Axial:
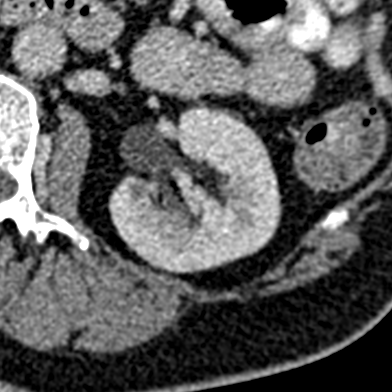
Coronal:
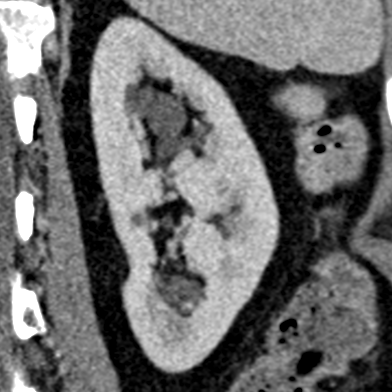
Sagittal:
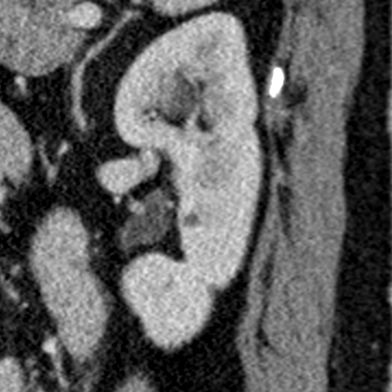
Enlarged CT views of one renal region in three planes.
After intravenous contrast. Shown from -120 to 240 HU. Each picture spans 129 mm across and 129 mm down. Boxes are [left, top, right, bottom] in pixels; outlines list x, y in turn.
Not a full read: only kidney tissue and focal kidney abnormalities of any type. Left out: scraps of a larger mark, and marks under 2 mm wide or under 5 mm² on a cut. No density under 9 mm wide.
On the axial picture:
Left kidney tissue: outline [197, 106, 222, 108, 247, 124, 259, 136, 271, 160, 275, 179, 279, 187, 279, 224, 271, 241, 246, 259, 237, 259, 231, 263, 202, 270, 194, 274, 175, 274, 157, 268, 138, 257, 137, 253, 120, 237, 109, 214, 109, 196, 114, 185, 121, 178, 125, 176, 139, 176, 147, 187, 142, 189, 139, 185, 134, 183, 131, 186, 131, 198, 136, 200, 142, 196, 142, 193, 146, 193, 156, 206, 170, 211, 185, 209, 189, 204, 193, 204, 194, 201, 192, 194, 195, 189, 205, 189, 222, 201, 227, 198, 229, 177, 218, 171, 212, 165, 202, 163, 188, 156, 185, 151, 184, 137, 183, 149, 179, 143, 179, 120, 184, 112], at the level of its mid portion.
The left kidney has an abnormality of 6 mm, medial part, at [129, 181, 144, 202].
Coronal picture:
Left kidney tissue: outline [119, 18, 132, 18, 146, 23, 168, 43, 207, 72, 225, 90, 259, 153, 260, 159, 268, 174, 271, 189, 279, 210, 279, 235, 276, 248, 265, 266, 255, 292, 242, 307, 228, 331, 212, 352, 200, 363, 182, 373, 167, 372, 152, 363, 143, 351, 127, 318, 123, 308, 123, 299, 124, 288, 129, 272, 128, 260, 123, 245, 112, 223, 111, 211, 99, 177, 98, 153, 94, 137, 92, 104, 89, 95, 90, 70, 99, 39, 110, 22].
5 mm abnormality of the left kidney, medial mid portion, at [128, 211, 144, 231].
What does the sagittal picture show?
Left kidney tissue: outline [210, 13, 231, 13, 241, 22, 245, 29, 251, 79, 257, 98, 257, 131, 258, 146, 261, 152, 260, 163, 262, 174, 259, 186, 259, 199, 255, 216, 250, 227, 247, 249, 243, 261, 228, 284, 211, 291, 212, 309, 202, 328, 182, 345, 175, 348, 161, 348, 149, 340, 145, 326, 128, 305, 124, 297, 122, 276, 133, 260, 146, 254, 159, 252, 177, 263, 183, 263, 186, 260, 181, 247, 180, 230, 176, 221, 180, 208, 180, 189, 175, 169, 163, 154, 131, 145, 118, 134, 115, 124, 115, 104, 118, 89, 127, 70, 134, 61, 157, 39, 170, 30, 184, 22].
Abnormality of the left kidney, mid portion, 5 mm, at [181, 211, 201, 230].
Axial [129, 181, 144, 202], coronal [128, 211, 144, 231] and sagittal [181, 211, 201, 230] show the same abnormality: left kidney, medial mid portion, transverse 4 mm, AP 6 mm, craniocaudal 5 mm.